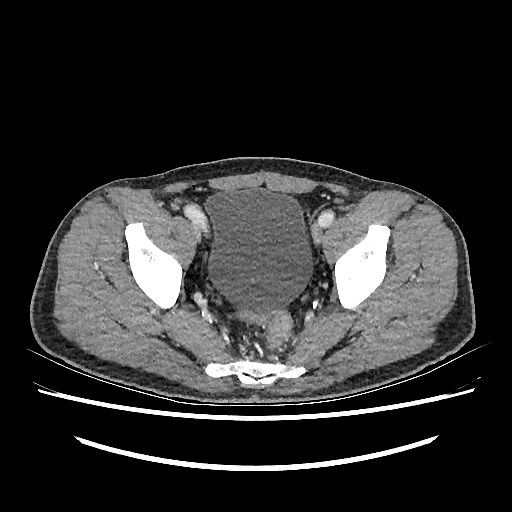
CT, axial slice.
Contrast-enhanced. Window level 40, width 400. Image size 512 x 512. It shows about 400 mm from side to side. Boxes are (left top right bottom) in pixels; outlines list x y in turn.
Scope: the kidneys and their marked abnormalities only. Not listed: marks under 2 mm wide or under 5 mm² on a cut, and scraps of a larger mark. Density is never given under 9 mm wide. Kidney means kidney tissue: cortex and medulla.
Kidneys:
No kidney is on this slice, which lies roughly 13 cm below the level of the kidneys.